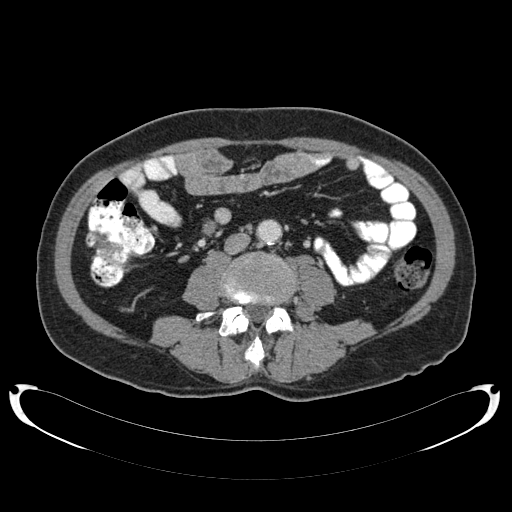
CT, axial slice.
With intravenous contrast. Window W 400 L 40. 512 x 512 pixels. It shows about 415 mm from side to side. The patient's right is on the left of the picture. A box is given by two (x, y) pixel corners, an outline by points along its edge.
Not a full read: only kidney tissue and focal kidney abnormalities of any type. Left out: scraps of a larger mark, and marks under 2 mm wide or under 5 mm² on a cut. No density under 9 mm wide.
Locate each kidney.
The slice lies below the level of the kidneys, by less than 3 cm; no kidney tissue is cut.
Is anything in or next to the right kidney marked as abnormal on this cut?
No.
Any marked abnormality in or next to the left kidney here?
No.